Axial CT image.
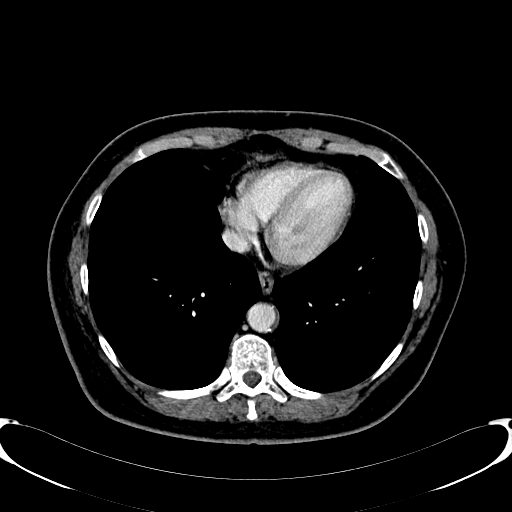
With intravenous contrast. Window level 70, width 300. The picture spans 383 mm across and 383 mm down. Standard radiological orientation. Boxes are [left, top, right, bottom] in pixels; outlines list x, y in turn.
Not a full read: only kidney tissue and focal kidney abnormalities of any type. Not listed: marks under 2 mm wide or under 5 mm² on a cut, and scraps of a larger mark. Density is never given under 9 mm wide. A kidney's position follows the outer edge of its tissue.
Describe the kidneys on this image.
No kidney is on this slice, which lies roughly 8 cm above the level of the kidneys.